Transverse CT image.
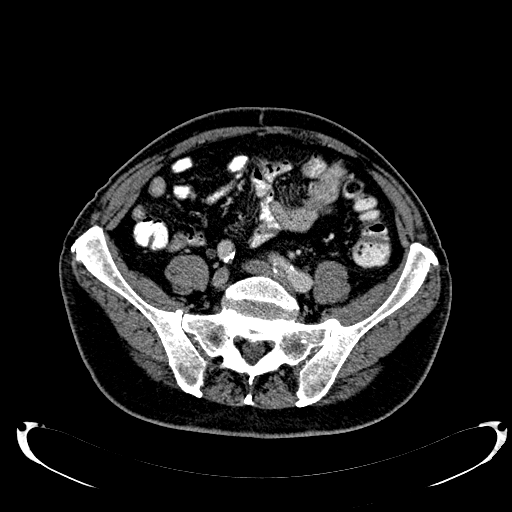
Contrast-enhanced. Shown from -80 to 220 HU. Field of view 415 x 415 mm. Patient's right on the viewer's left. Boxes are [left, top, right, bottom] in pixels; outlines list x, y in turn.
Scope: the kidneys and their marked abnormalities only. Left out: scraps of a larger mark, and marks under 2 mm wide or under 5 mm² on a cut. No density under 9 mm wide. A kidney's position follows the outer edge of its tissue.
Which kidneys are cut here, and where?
No kidney is on this slice, which lies about 5 cm below the level of the kidneys.
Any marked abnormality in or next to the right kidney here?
No.
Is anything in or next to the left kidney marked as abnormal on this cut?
No.